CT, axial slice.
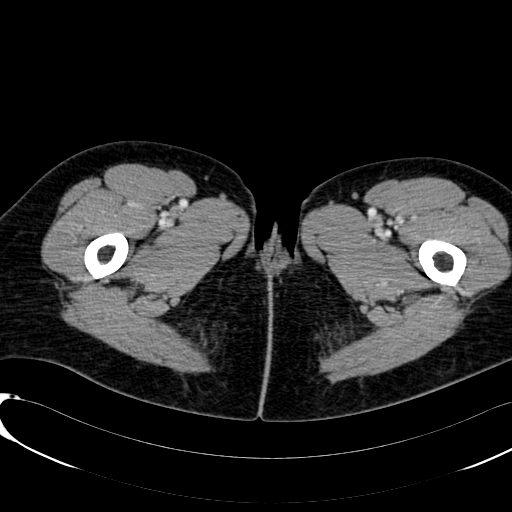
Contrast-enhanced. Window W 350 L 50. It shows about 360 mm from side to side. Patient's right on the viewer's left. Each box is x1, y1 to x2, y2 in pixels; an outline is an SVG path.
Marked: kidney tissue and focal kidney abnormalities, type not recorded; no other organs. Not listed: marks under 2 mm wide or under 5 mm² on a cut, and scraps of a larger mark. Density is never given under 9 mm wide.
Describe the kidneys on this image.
This slice is roughly 25 cm below the level of the kidneys and shows no kidney.